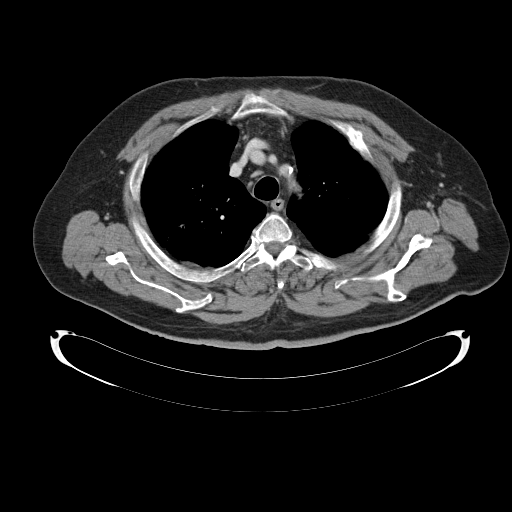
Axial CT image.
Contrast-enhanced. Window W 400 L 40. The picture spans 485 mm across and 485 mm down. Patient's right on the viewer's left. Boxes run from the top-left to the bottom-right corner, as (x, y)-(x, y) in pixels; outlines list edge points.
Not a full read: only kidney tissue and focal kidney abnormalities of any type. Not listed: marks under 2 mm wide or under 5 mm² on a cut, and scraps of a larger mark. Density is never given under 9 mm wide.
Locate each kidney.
This slice is roughly 21 cm above the level of the kidneys and shows no kidney.
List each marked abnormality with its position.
None.